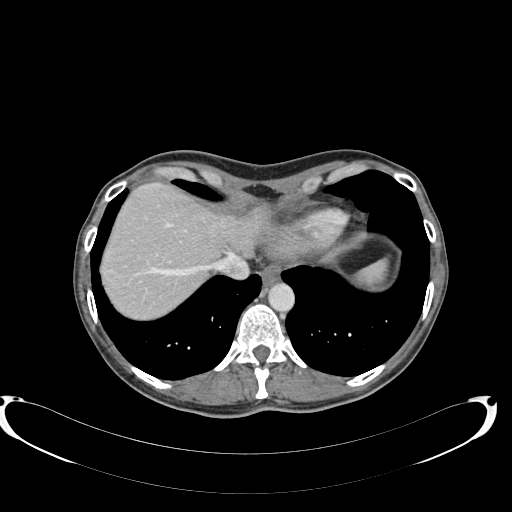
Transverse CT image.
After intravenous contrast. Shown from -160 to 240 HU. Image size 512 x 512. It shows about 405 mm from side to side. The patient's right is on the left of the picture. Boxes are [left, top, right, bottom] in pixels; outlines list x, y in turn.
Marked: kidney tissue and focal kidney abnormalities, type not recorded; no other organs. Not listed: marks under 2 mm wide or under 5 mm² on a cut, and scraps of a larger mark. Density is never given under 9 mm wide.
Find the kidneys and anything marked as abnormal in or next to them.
No kidney is on this slice, which lies about 4 cm above the level of the kidney.